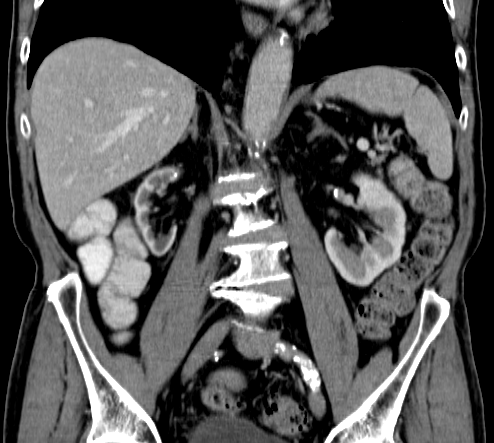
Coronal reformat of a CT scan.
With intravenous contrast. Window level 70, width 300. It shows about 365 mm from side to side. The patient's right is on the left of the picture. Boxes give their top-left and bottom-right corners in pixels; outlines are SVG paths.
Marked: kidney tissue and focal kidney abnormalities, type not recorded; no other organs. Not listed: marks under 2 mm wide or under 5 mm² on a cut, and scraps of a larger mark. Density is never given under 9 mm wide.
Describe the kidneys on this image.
The right renal parenchyma is at x1=132 y1=165 x2=181 y2=259. The left renal parenchyma is at x1=323 y1=171 x2=408 y2=289.
No focal abnormality is marked in either kidney on this image.